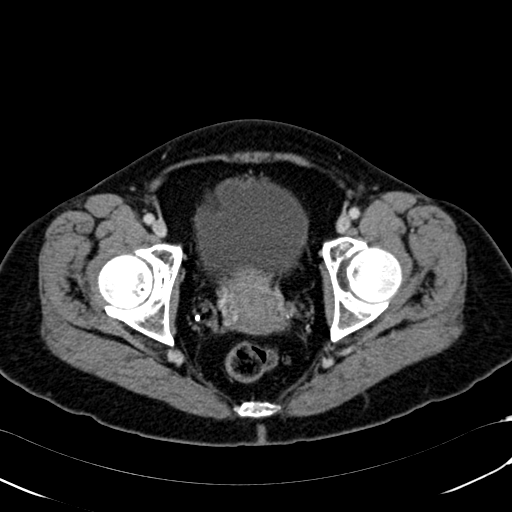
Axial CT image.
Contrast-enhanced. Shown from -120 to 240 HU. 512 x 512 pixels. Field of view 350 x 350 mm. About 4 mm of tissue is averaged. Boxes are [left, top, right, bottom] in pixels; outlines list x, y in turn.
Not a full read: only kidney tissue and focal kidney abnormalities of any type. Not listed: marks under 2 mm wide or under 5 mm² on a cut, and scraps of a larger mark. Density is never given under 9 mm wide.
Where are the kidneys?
This slice is about 14 cm below the level of the kidneys and shows no kidney.
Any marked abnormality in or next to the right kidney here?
No.
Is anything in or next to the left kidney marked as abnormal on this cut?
No.